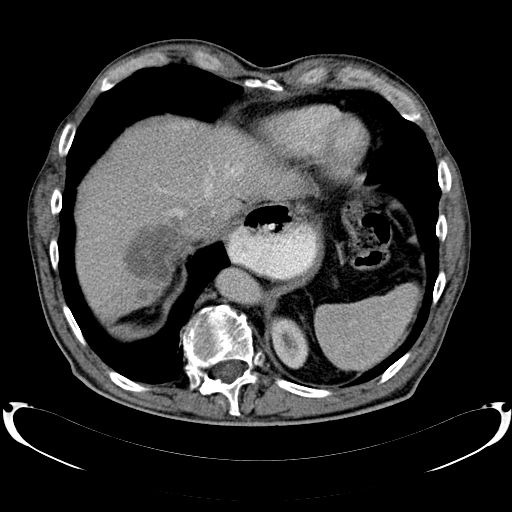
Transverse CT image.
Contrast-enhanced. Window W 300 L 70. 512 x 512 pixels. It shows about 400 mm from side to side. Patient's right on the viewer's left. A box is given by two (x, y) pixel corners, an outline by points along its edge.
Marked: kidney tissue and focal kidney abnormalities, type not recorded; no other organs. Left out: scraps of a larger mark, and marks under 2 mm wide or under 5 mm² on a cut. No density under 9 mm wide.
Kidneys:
No right kidney on this image. Left kidney tissue: (271, 318)-(309, 371), at the level of its upper third.
The left kidney shows no marked lesion here.